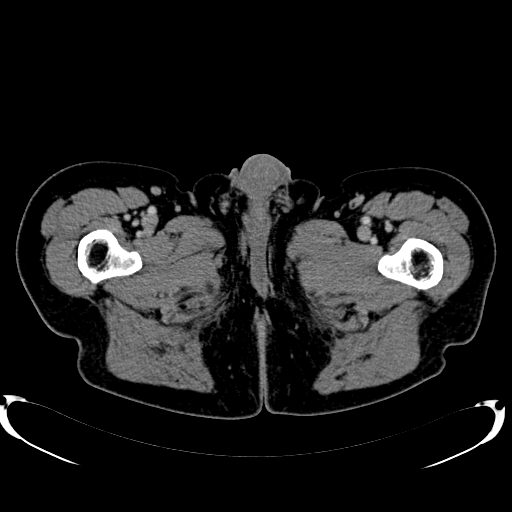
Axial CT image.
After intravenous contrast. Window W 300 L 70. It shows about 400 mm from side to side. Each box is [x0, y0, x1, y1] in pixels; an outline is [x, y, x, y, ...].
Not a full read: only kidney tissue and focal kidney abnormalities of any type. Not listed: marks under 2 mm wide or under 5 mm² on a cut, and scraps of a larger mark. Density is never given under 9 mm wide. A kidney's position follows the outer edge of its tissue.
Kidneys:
This slice is roughly 24 cm below the level of the kidneys and shows no kidney.